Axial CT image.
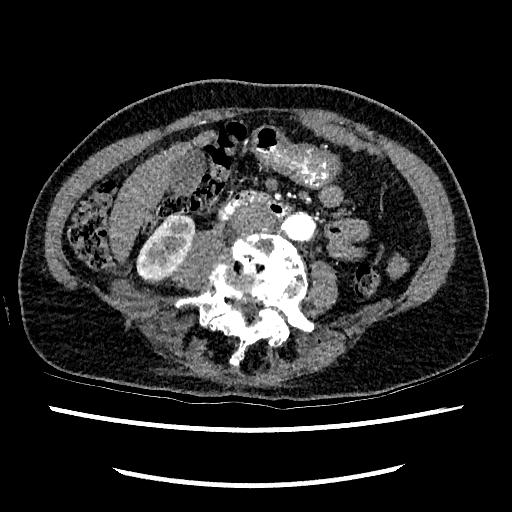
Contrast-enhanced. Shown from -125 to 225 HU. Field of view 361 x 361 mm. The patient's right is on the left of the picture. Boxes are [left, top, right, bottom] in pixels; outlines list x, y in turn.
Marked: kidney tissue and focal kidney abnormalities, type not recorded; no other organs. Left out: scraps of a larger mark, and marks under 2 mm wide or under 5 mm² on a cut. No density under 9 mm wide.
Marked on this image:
Right kidney [136, 214, 195, 281], cut through its lower pole. The left kidney is not seen on this cut.
No focal abnormality is marked in the right kidney on this image.